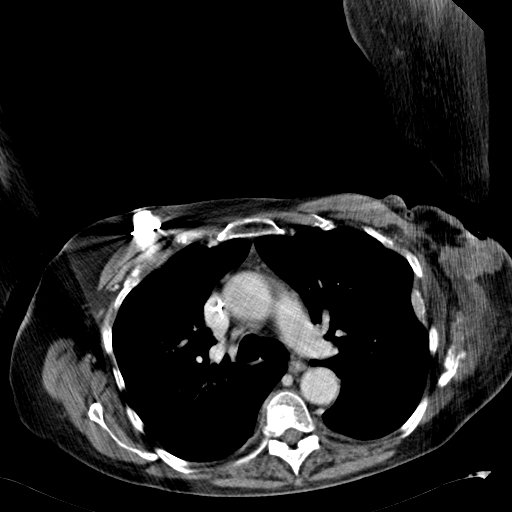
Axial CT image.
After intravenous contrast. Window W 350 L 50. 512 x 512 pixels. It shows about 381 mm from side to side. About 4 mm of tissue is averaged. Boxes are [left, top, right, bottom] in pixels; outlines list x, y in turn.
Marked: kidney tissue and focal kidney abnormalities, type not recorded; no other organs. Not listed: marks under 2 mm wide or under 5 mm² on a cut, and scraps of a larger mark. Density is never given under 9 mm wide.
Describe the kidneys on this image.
The slice lies above the level of the kidneys, by about 13 cm; no kidney tissue is cut.